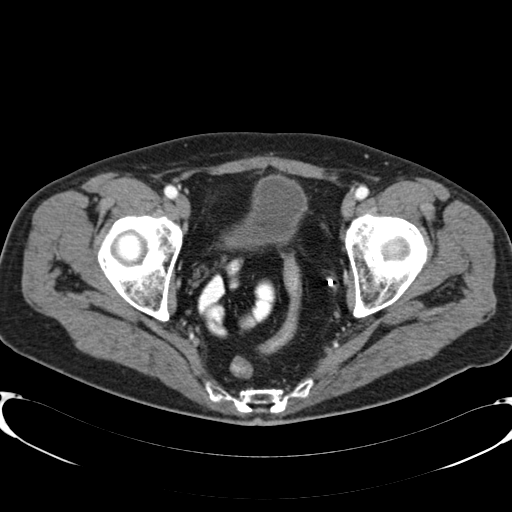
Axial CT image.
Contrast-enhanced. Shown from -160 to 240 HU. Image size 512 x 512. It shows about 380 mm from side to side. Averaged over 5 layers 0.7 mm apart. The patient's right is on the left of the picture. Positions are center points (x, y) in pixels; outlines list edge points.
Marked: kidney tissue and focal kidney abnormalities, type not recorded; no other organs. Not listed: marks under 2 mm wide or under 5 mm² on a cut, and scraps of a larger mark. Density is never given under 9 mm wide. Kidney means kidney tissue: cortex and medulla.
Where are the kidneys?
This slice is about 17 cm below the level of the kidneys and shows no kidney.
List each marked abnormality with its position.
None.